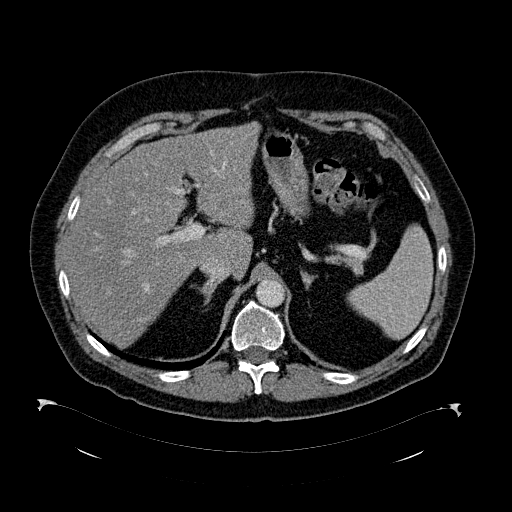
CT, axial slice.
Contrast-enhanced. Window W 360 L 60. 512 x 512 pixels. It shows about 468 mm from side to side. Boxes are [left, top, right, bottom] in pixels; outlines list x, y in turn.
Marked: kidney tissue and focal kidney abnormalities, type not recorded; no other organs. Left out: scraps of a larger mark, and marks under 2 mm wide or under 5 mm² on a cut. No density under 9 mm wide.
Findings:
No kidney is on this slice, which lies less than 3 cm above the level of the kidneys.